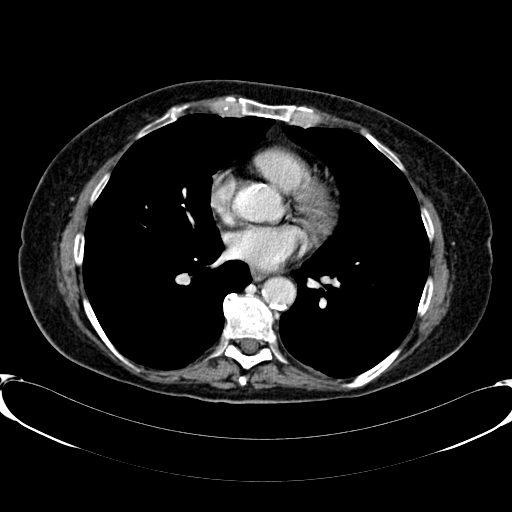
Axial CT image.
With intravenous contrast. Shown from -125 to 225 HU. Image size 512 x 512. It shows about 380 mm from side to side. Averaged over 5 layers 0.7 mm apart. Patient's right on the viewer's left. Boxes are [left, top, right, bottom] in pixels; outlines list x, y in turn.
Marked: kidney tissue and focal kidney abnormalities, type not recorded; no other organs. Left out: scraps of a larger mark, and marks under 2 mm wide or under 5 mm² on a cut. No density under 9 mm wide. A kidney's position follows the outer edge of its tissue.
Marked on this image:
The slice lies above the level of the kidney, by about 15 cm; no kidney tissue is cut.